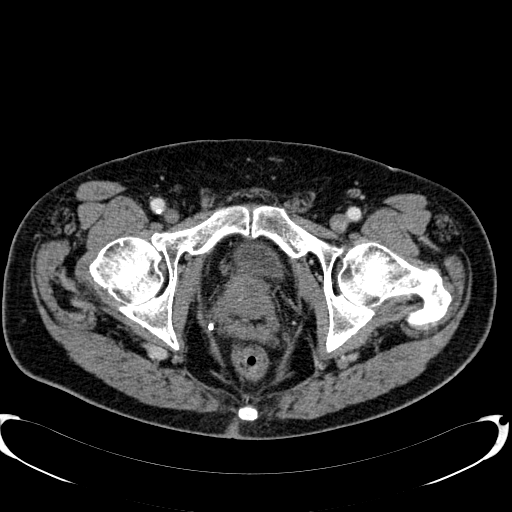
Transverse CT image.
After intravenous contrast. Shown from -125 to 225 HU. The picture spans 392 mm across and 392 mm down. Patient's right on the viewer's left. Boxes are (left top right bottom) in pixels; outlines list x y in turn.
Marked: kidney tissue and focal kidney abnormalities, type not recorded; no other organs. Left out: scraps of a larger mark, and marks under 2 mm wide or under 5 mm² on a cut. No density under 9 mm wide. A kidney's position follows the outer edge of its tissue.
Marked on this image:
The slice lies below the level of the kidneys, by roughly 15 cm; no kidney tissue is cut.